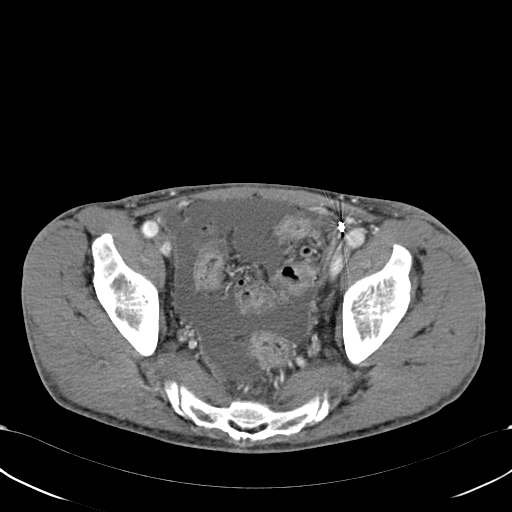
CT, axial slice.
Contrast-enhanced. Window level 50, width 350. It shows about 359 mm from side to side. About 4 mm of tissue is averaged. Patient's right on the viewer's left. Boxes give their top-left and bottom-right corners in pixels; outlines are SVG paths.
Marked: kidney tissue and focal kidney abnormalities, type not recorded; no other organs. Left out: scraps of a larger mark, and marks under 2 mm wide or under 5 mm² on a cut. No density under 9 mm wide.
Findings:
The slice lies below the level of the kidney, by roughly 11 cm; no kidney tissue is cut.